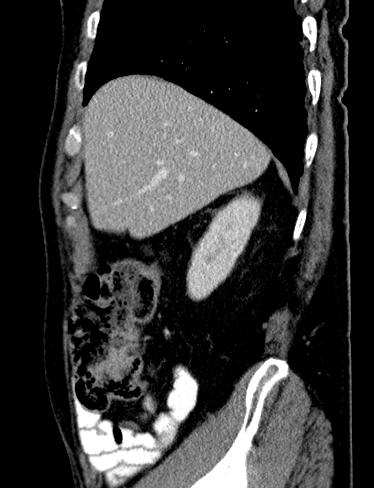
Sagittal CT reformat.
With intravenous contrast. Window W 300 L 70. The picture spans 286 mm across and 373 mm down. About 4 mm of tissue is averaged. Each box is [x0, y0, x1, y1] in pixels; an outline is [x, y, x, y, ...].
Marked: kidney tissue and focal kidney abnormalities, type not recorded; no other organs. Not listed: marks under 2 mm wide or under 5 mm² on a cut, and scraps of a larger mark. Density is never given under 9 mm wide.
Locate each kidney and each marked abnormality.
Right kidney tissue: [185, 193, 262, 302].
The right kidney shows no marked focal lesion here.